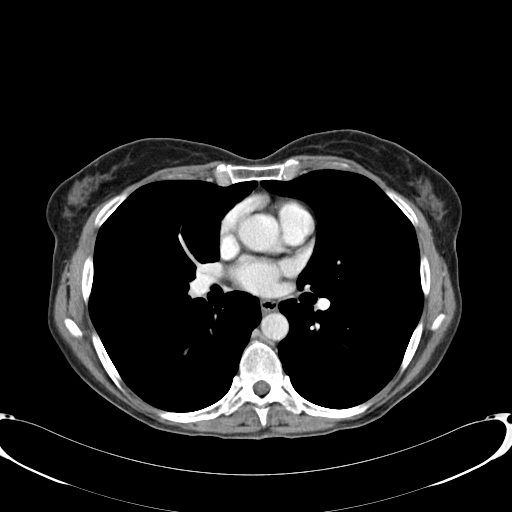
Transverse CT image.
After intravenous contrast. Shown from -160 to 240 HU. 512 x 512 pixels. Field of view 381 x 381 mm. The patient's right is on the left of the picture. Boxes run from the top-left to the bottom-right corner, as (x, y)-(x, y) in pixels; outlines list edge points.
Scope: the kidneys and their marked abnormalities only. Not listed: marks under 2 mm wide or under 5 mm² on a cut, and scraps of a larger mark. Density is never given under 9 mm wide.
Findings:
No kidney is on this slice, which lies roughly 13 cm above the level of the kidneys.